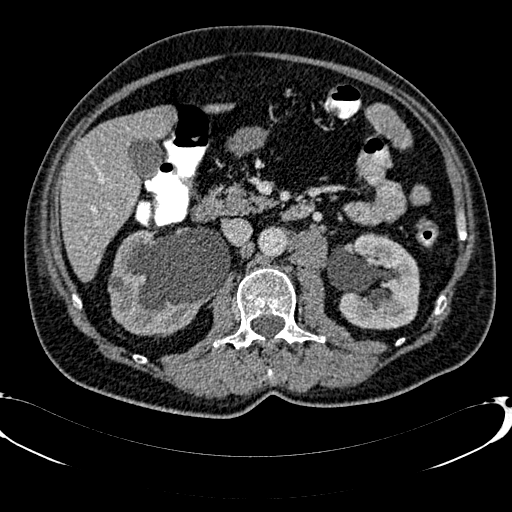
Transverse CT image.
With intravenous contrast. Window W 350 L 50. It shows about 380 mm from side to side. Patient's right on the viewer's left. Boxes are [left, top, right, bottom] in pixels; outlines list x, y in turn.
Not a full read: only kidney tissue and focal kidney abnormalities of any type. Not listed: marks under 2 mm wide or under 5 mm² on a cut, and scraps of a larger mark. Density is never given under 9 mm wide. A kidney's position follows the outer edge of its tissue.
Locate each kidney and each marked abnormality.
Right kidney tissue: outline [139, 230, 147, 230, 149, 233, 151, 233, 155, 243, 147, 245, 136, 252, 129, 261, 127, 265, 132, 273, 141, 279, 138, 285, 139, 297, 141, 302, 147, 308, 152, 310, 162, 310, 169, 305, 178, 306, 195, 304, 198, 306, 194, 318, 185, 327, 174, 331, 170, 334, 138, 335, 132, 333, 117, 324, 112, 317, 110, 297, 108, 295, 107, 287, 112, 286, 114, 289, 116, 288, 116, 290, 119, 292, 123, 289, 124, 286, 124, 283, 120, 277, 112, 277, 112, 271, 117, 252, 123, 241, 128, 236]; the slice crosses its interpolar region. Left kidney tissue: outline [362, 236, 385, 237, 395, 241, 410, 253, 412, 258, 418, 265, 420, 282, 418, 313, 416, 314, 414, 321, 409, 323, 408, 325, 397, 327, 396, 329, 364, 329, 363, 327, 353, 325, 342, 315, 340, 311, 340, 300, 342, 296, 353, 292, 354, 294, 360, 295, 363, 299, 366, 299, 366, 301, 371, 303, 372, 305, 376, 306, 383, 300, 389, 298, 389, 296, 391, 295, 391, 292, 389, 291, 388, 282, 389, 280, 396, 277, 395, 273, 391, 269, 384, 267, 380, 264, 369, 263, 354, 249, 354, 243, 358, 238], cut through its interpolar region.
[{"finding": "focal abnormality", "kidney": "right", "site": "anterolateral part", "size": "14 mm", "density": "attenuation near 10 HU, close to water in density, lower than the kidney tissue beside it (about 75 HU)", "location": "[107, 274, 125, 293]"}]
No focal abnormality is marked in the left kidney on this image.